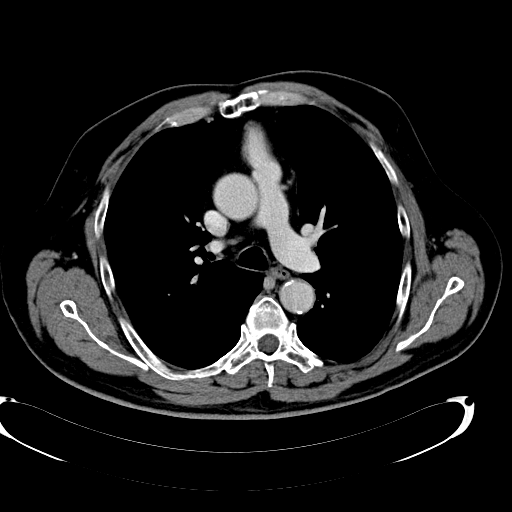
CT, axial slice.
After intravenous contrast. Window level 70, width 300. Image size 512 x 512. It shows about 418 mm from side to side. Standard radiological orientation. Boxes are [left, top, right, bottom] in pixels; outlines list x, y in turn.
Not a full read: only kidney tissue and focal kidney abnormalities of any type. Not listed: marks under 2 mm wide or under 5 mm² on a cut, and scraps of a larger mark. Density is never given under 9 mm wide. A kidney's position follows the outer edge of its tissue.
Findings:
No kidney is on this slice, which lies roughly 18 cm above the level of the kidneys.